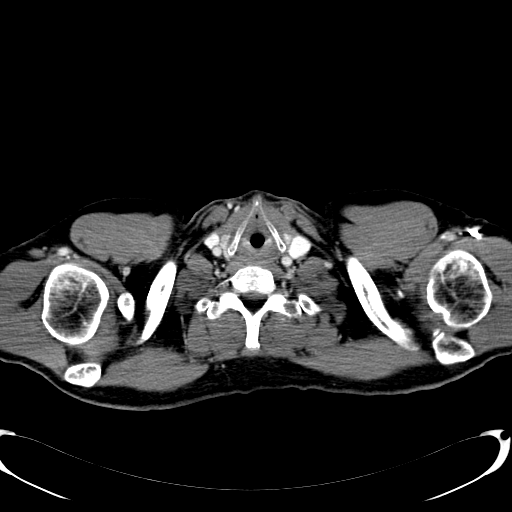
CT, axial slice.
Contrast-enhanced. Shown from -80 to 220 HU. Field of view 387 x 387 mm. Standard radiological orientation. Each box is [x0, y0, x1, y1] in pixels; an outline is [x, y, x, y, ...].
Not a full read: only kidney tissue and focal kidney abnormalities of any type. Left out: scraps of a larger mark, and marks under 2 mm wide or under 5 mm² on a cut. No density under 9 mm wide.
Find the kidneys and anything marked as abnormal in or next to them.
No kidney is on this slice, which lies roughly 26 cm above the level of the kidney.